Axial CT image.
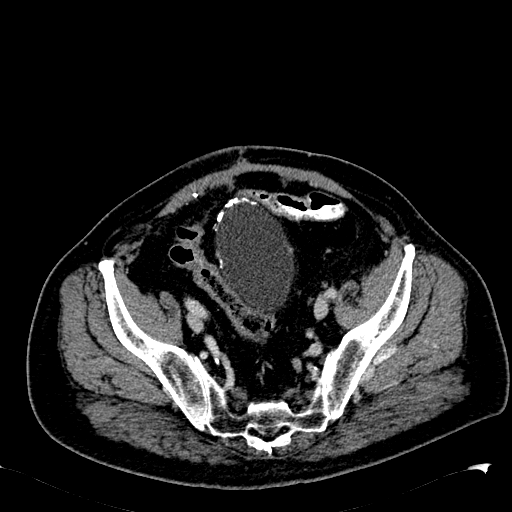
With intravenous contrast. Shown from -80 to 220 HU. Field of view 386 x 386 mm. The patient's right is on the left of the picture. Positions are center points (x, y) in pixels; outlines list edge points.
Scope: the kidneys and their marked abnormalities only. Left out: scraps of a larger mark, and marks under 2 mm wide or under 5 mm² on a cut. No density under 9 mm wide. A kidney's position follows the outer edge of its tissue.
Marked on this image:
No kidney is on this slice, which lies about 8 cm below the level of the kidney.